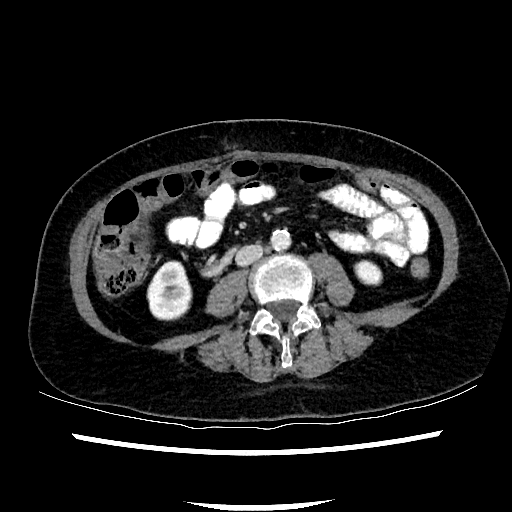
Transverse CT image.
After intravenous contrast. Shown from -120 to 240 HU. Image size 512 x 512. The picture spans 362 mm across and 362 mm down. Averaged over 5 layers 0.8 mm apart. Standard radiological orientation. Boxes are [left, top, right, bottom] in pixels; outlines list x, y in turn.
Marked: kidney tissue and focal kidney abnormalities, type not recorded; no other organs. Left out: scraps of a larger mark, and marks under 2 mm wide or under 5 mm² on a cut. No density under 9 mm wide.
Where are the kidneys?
Right kidney tissue: outline [169, 262, 179, 262, 183, 269, 191, 292, 191, 304, 188, 309, 174, 319, 160, 318, 154, 315, 151, 310, 148, 299, 149, 286, 157, 272, 166, 264, 165, 263], cut through its lower pole. Left kidney tissue: outline [361, 262, 369, 262, 373, 264, 378, 269, 380, 273, 380, 281, 377, 284, 370, 285, 360, 279, 357, 274, 357, 266], cut through its lower pole.
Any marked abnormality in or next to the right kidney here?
No. No focal abnormality is marked in the right kidney on this image.
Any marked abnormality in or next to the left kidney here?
No. The left kidney shows no marked focal abnormality here.